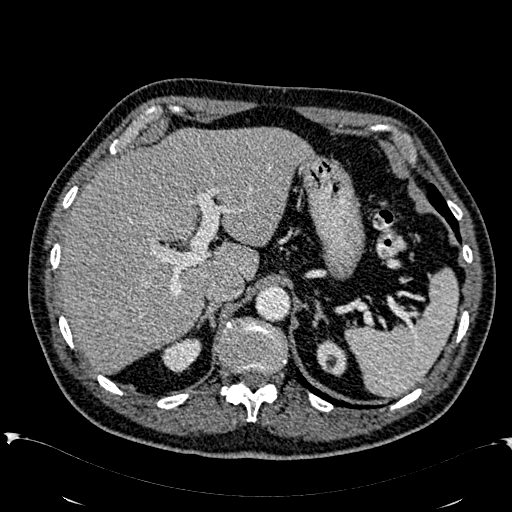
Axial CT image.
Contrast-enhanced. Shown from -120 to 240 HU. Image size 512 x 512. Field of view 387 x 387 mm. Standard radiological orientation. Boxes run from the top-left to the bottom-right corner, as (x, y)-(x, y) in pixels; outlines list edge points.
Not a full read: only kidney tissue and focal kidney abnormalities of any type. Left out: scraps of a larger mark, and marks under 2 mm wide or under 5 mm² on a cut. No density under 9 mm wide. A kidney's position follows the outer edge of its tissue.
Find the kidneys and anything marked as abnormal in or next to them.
The right renal parenchyma is at (161, 338)-(203, 374), at the level of its upper third. Left kidney tissue: outline (328, 340) (332, 341) (334, 344) (336, 344) (345, 353) (345, 358) (347, 359) (347, 366) (345, 367) (344, 372) (341, 374) (332, 374) (330, 372) (331, 369) (336, 367) (338, 362) (338, 358) (333, 354) (329, 354) (326, 358) (325, 361) (326, 370) (321, 368) (321, 366) (319, 364) (318, 347) (321, 343); the slice crosses its upper third.
Focal lesion of the left kidney, 12 x 10 mm, at (324, 353)-(339, 371); mean about -15 HU, lower than the kidney tissue beside it (about 135 HU).
No focal lesion is recorded in the right kidney on this cut.